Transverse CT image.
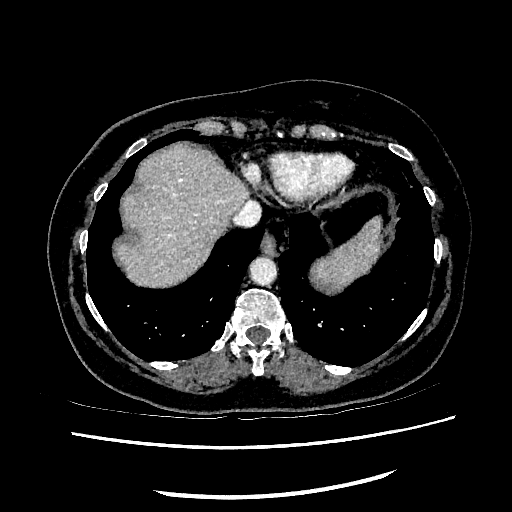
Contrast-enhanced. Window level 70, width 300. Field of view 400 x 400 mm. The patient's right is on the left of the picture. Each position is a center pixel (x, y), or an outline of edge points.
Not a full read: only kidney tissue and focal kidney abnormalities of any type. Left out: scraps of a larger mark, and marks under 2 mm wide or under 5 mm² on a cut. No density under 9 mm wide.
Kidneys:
This slice is roughly 3 cm above the level of the kidneys and shows no kidney.